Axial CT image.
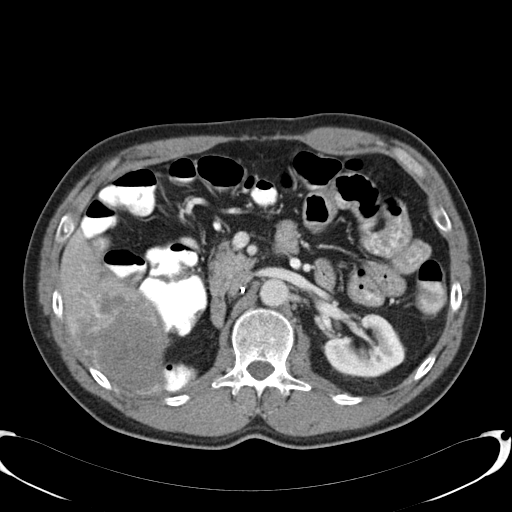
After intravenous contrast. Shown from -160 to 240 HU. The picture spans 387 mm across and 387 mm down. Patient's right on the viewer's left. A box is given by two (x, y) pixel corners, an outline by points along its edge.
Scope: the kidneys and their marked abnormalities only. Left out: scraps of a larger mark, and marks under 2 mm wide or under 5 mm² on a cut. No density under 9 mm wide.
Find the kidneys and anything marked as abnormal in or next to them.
There is no right kidney. Left kidney tissue: (322, 313)-(407, 379), at the level of its interpolar region.
The left kidney shows no marked focal lesion here.